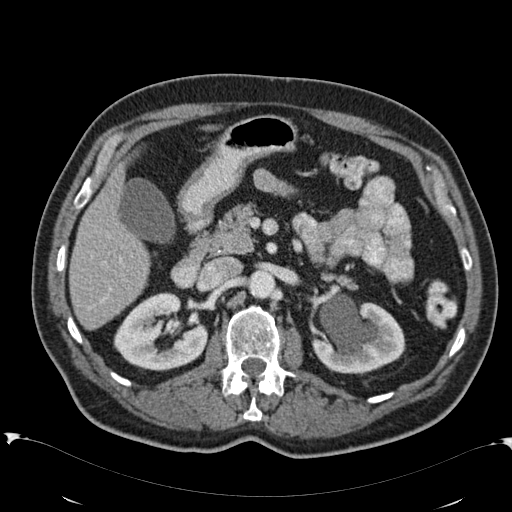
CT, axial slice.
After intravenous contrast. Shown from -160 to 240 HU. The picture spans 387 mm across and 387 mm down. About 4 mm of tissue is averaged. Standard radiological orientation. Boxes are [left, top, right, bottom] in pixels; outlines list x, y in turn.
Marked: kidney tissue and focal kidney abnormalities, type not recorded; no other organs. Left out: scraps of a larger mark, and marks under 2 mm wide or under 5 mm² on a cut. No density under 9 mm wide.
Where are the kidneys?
The right renal parenchyma is at [112, 291, 210, 372]; the slice crosses its interpolar region. Left kidney tissue: [312, 301, 406, 375], cut through its interpolar region.
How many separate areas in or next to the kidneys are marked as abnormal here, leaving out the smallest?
None.
No focal lesion is recorded in either kidney on this cut.